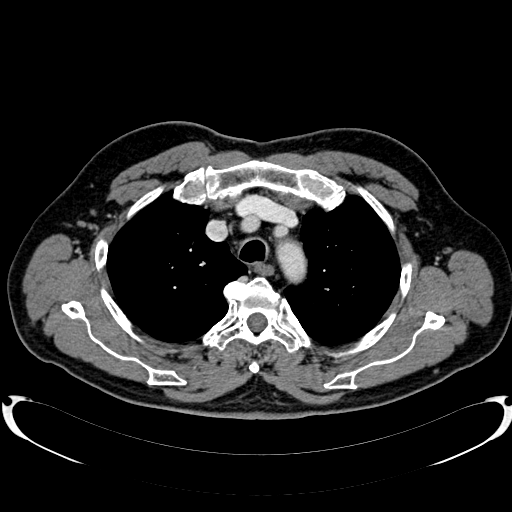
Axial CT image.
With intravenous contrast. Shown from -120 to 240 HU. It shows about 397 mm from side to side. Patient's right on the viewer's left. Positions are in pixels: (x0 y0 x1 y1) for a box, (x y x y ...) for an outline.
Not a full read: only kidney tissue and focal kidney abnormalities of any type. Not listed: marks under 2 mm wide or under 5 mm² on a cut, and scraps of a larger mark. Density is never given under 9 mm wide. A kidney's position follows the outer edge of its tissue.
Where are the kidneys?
No kidney is on this slice, which lies roughly 22 cm above the level of the kidneys.
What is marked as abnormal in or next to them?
None.